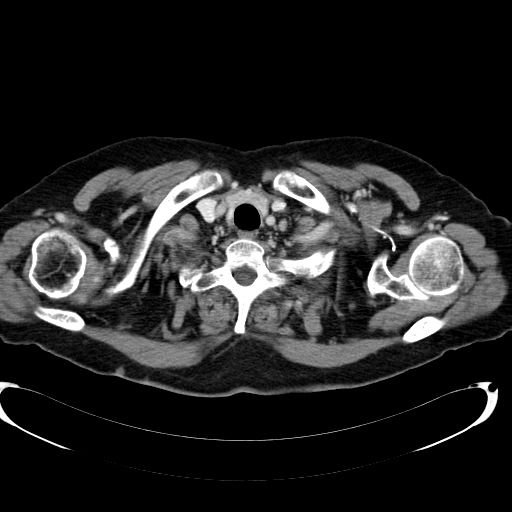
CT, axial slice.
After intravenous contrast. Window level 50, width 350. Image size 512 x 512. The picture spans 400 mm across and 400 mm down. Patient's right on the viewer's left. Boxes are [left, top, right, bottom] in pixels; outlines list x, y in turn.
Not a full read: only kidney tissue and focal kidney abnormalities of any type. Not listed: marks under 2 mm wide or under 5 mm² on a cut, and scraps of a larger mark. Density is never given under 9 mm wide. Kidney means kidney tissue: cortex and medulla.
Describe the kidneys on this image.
No kidney is on this slice, which lies about 29 cm above the level of the kidneys.